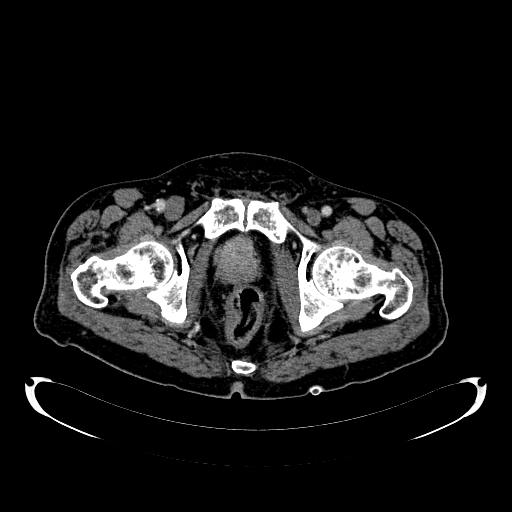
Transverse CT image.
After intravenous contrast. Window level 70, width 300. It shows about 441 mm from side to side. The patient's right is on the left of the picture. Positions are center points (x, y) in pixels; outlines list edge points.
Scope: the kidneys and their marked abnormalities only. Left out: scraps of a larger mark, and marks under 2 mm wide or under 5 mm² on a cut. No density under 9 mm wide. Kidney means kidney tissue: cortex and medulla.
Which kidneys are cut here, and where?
The slice lies below the level of the kidneys, by about 13 cm; no kidney tissue is cut.
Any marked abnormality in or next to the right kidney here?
No.
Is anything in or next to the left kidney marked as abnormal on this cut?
No.